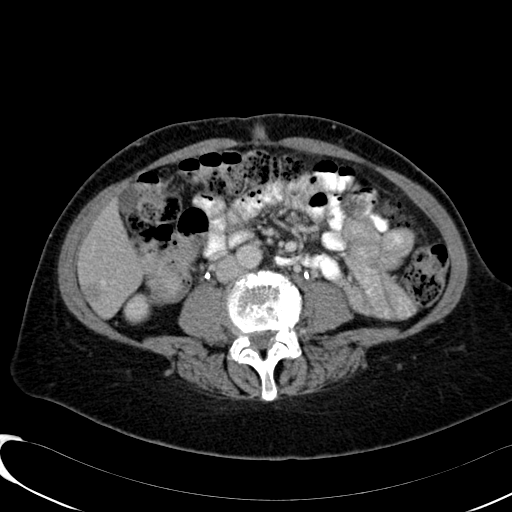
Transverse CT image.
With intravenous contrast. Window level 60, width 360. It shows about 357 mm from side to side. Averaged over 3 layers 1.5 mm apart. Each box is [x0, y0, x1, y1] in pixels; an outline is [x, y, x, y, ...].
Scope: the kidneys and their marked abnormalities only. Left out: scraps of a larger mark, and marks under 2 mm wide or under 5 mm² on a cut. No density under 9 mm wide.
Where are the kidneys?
Right kidney tissue: outline [136, 295, 144, 295, 146, 297, 150, 312, 148, 317, 144, 318, 143, 320, 141, 321, 131, 321, 126, 317, 125, 313, 126, 305], at the level of its lower pole. No left kidney on this image.
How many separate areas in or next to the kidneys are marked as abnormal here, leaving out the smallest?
None.
No abnormality is recorded in the right kidney on this cut.